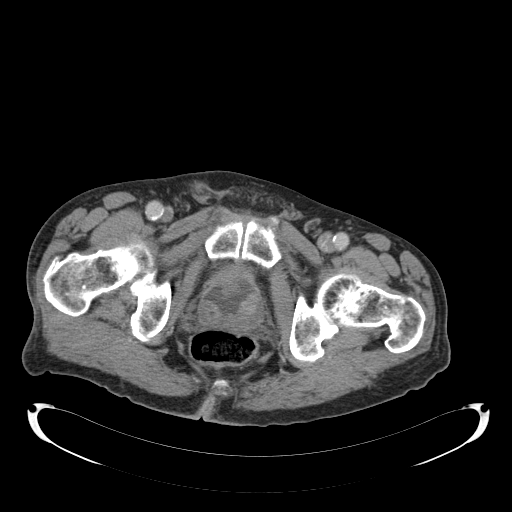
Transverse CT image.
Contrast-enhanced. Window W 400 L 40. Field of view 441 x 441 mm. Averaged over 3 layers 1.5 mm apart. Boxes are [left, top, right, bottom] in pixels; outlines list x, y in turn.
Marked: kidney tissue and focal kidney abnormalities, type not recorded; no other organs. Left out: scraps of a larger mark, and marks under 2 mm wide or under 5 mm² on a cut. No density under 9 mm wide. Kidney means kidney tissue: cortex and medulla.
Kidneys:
The slice lies below the level of the kidneys, by about 15 cm; no kidney tissue is cut.